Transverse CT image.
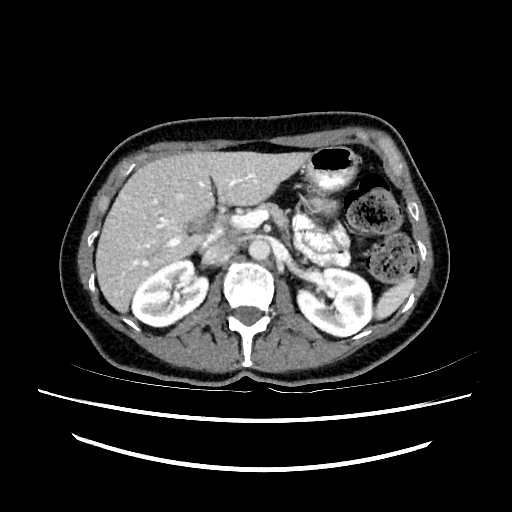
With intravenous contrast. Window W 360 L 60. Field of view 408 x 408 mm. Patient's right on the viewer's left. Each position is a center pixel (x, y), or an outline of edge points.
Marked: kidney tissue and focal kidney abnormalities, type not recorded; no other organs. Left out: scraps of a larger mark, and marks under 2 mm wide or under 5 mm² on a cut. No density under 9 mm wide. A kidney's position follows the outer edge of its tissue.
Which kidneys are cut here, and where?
Right kidney tissue: outline (181, 260) (193, 262) (194, 277) (207, 278) (209, 282) (209, 289) (206, 298) (195, 310) (189, 313) (178, 322) (171, 325) (154, 327) (139, 321) (135, 317) (133, 312) (133, 299) (138, 287) (162, 268). Left kidney tissue: outline (327, 268) (343, 269) (346, 272) (358, 275) (366, 281) (371, 290) (373, 299) (372, 318) (366, 325) (359, 329) (360, 332) (357, 332) (351, 336) (332, 336) (332, 334) (325, 332) (309, 321) (299, 308) (298, 294) (302, 290) (310, 291) (318, 298) (325, 299) (326, 305) (329, 307) (334, 305) (335, 295) (326, 294) (328, 291) (326, 287) (324, 289) (323, 286) (323, 274) (324, 270), cut through its middle third.
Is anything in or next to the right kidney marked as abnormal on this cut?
No. The right kidney shows no marked focal lesion here.
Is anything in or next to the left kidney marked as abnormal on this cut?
No. No focal lesion is recorded in the left kidney on this cut.